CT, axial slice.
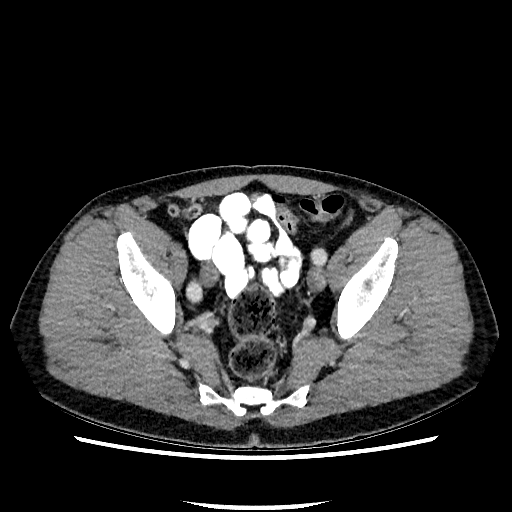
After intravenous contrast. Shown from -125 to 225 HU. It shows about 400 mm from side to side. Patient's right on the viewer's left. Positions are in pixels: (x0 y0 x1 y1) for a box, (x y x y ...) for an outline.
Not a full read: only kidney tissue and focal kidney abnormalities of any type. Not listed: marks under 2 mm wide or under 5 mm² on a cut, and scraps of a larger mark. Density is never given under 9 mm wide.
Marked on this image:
No kidney is on this slice, which lies about 15 cm below the level of the kidneys.